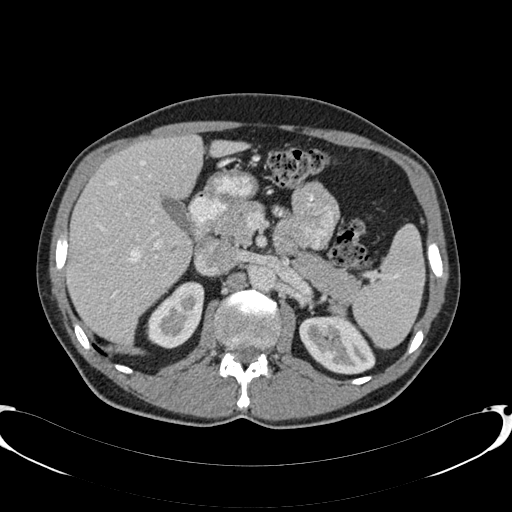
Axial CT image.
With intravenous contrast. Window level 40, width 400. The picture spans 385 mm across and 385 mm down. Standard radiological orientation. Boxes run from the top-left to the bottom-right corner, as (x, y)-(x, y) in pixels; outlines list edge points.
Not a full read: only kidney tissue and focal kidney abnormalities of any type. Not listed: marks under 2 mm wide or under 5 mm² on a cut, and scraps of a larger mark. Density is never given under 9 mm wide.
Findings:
Right kidney tissue: (147, 281)-(206, 350); the slice crosses its upper pole. The left renal parenchyma is at (297, 315)-(378, 376), cut through its upper pole.
No focal abnormality is marked in either kidney on this image.